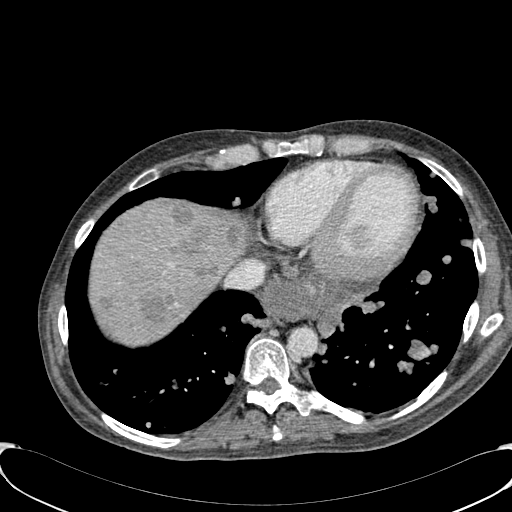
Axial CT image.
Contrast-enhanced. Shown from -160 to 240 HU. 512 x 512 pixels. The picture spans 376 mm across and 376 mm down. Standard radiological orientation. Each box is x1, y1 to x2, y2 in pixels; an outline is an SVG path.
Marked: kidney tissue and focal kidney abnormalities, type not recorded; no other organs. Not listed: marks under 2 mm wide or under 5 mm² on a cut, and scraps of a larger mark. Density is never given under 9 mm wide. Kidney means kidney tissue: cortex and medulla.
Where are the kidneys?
No kidney is on this slice, which lies roughly 8 cm above the level of the kidneys.
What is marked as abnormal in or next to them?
None.